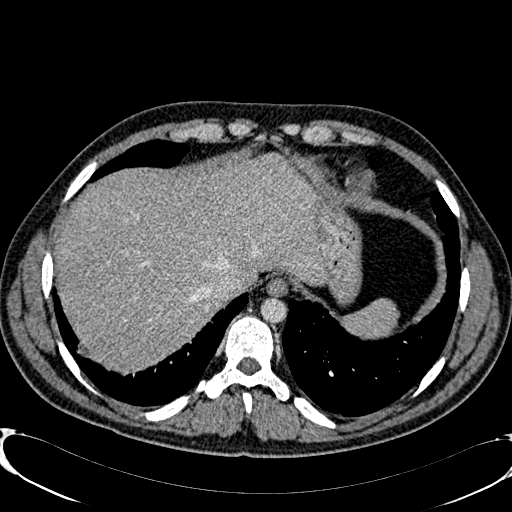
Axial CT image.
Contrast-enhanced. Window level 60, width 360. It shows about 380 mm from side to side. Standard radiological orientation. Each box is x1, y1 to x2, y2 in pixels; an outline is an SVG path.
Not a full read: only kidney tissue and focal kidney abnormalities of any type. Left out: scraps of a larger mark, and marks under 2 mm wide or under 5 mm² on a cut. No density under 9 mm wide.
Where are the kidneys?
The slice lies above the level of the kidneys, by roughly 5 cm; no kidney tissue is cut.
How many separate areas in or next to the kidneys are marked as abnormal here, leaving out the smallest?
None.